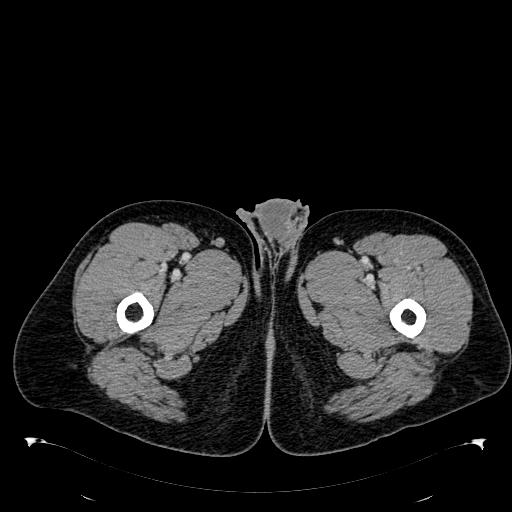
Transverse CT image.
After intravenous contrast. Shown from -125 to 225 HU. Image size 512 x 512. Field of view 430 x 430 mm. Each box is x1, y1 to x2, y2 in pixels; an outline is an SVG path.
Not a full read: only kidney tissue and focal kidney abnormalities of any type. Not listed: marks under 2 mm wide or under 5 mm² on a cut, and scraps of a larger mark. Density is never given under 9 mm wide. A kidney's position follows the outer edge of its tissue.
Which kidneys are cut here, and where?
The slice lies below the level of the kidneys, by roughly 31 cm; no kidney tissue is cut.
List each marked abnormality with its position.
None.